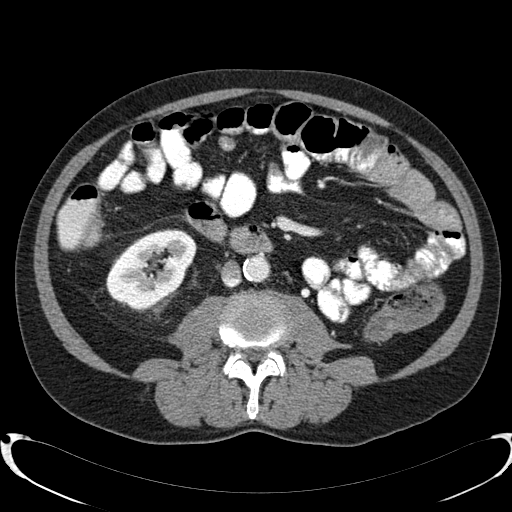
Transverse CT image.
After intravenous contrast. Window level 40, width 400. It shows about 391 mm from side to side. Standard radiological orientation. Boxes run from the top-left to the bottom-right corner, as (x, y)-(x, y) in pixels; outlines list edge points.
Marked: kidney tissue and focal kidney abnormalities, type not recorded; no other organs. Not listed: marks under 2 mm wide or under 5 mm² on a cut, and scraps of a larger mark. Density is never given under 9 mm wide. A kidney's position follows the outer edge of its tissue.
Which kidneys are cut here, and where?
Right kidney tissue: outline (165, 230) (178, 230) (187, 234) (191, 240) (193, 238) (197, 249) (190, 266) (188, 266) (186, 269) (185, 278) (183, 279) (179, 287) (175, 291) (171, 292) (164, 299) (159, 301) (152, 308) (147, 310) (137, 310) (129, 305) (124, 304) (123, 302) (115, 300) (111, 295) (109, 288) (107, 287) (107, 278) (109, 277) (111, 268) (118, 260) (120, 255) (128, 247) (133, 245) (141, 238) (146, 237) (149, 234). The left renal fossa holds no kidney.
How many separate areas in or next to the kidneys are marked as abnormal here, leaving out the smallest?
None to list on this cut.